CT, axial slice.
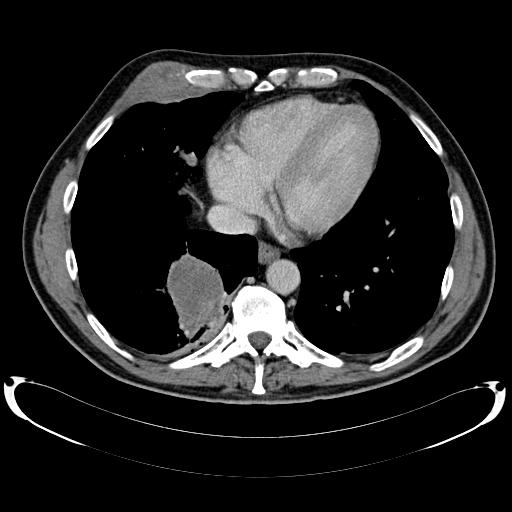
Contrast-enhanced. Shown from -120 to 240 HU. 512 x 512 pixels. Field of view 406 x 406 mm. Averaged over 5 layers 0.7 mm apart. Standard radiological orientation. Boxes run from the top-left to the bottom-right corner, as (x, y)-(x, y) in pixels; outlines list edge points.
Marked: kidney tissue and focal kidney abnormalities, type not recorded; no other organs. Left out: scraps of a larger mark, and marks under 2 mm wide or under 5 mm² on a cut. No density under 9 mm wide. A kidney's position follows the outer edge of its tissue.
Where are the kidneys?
This slice is about 7 cm above the level of the kidneys and shows no kidney.
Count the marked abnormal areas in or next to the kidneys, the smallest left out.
None.